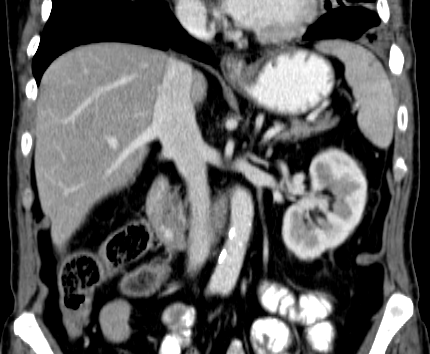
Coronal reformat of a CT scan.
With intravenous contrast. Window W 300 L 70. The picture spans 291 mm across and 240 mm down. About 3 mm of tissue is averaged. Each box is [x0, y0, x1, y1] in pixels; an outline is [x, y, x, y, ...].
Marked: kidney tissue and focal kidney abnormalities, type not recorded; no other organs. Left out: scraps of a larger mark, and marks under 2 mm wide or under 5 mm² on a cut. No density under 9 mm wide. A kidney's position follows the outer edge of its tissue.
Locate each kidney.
No right kidney on this image. The left renal parenchyma is at [280, 148, 368, 263].
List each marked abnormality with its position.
No lesion is recorded in the left kidney on this cut.